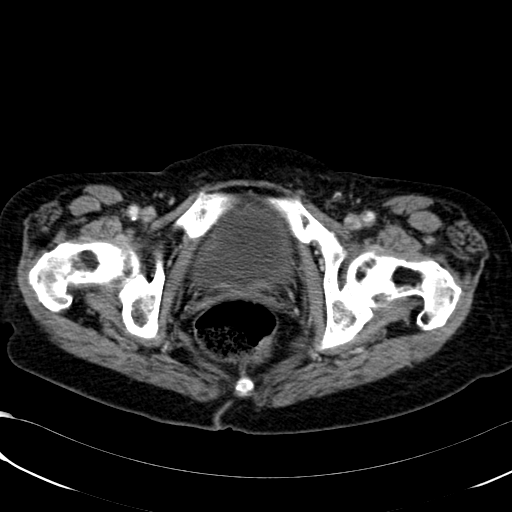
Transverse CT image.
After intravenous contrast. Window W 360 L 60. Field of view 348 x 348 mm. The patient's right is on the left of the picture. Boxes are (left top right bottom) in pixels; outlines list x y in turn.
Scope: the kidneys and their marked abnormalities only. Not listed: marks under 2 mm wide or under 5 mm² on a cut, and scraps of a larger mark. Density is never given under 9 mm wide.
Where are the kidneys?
No kidney is on this slice, which lies roughly 17 cm below the level of the kidneys.
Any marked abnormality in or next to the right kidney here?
No.
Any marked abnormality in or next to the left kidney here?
No.